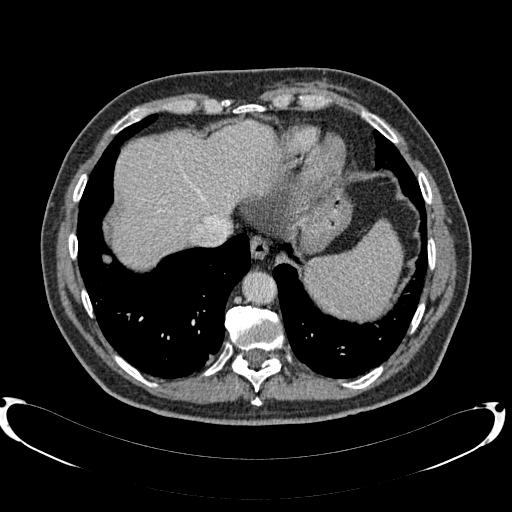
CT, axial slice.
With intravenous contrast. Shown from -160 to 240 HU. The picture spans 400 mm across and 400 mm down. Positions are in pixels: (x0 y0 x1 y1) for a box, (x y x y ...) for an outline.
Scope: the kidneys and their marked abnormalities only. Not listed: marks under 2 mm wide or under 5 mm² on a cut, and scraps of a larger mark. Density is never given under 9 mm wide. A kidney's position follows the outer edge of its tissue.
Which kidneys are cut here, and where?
No kidney is on this slice, which lies about 4 cm above the level of the kidneys.
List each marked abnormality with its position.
None.